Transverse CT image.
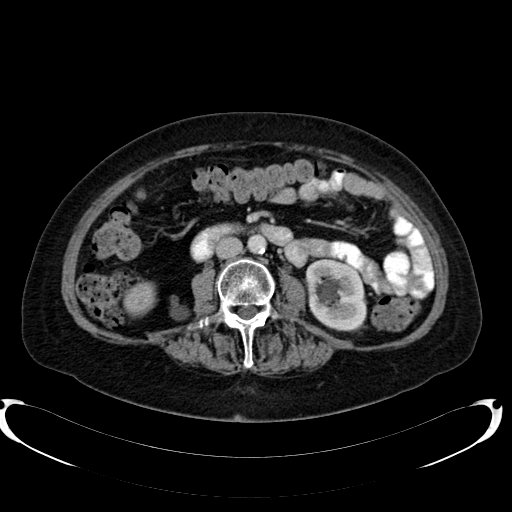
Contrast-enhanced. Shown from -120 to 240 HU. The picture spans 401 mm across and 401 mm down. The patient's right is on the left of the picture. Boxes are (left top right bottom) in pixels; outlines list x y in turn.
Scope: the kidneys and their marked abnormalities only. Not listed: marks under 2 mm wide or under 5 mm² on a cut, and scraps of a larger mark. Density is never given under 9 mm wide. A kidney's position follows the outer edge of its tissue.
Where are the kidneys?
Right kidney tissue: (123 280 156 317), at the level of its lower pole. Left kidney (304 257 368 333); the slice crosses its lower pole.
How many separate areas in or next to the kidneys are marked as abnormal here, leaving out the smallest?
None.
No lesion is recorded in either kidney on this cut.